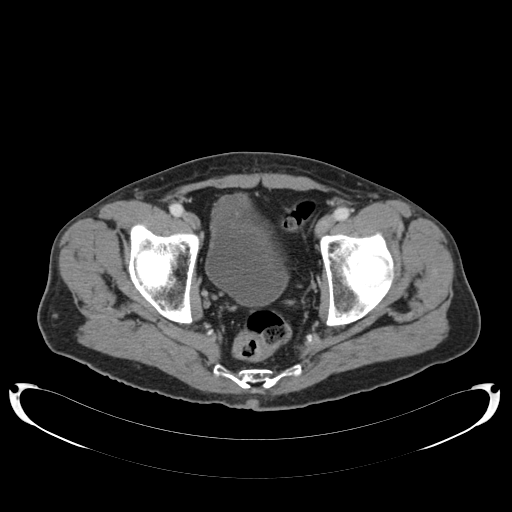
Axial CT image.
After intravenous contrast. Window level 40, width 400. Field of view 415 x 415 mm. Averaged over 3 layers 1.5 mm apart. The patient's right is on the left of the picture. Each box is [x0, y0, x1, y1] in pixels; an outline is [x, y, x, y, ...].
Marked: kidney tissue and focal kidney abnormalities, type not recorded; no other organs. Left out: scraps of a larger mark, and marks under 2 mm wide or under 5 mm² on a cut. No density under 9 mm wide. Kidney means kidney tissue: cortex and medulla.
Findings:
This slice is about 16 cm below the level of the kidneys and shows no kidney.